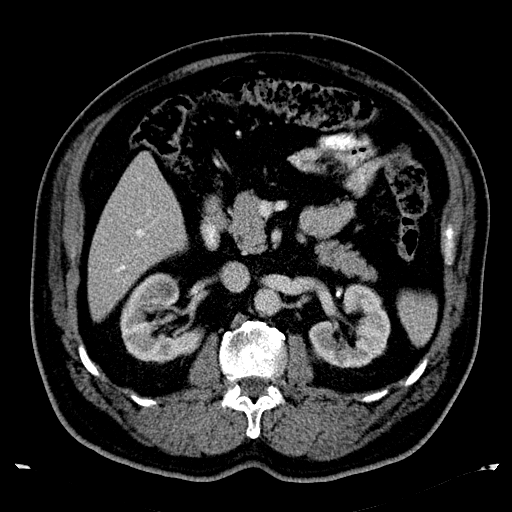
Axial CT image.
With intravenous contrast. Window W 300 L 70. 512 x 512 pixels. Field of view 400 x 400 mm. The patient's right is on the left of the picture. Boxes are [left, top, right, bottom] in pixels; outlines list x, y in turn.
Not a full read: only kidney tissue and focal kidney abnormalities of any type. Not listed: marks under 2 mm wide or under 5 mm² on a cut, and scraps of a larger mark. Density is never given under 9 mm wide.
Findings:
Right kidney tissue: outline [154, 274, 168, 275, 166, 277, 171, 280, 163, 281, 159, 285, 159, 289, 164, 294, 172, 294, 175, 291, 174, 283, 179, 285, 180, 295, 178, 301, 174, 305, 163, 309, 153, 309, 146, 314, 145, 320, 151, 324, 151, 335, 156, 339, 159, 337, 179, 338, 189, 330, 200, 329, 202, 331, 200, 342, 194, 351, 182, 354, 173, 360, 166, 361, 164, 363, 142, 360, 132, 355, 125, 345, 123, 329, 121, 335, 121, 318, 122, 320, 123, 311, 124, 309, 127, 309, 129, 307, 127, 301, 136, 287], at the level of its mid portion. The left renal parenchyma is at [308, 282, 392, 369].
Focal abnormality of the right kidney, anterolateral part, 5 x 4 mm, at [122, 302, 130, 310].
Focal abnormality of the right kidney, at [158, 280, 176, 296]; seen only at its margin on this cut.